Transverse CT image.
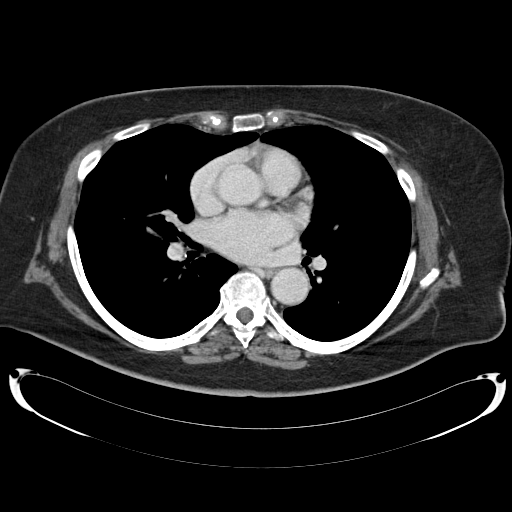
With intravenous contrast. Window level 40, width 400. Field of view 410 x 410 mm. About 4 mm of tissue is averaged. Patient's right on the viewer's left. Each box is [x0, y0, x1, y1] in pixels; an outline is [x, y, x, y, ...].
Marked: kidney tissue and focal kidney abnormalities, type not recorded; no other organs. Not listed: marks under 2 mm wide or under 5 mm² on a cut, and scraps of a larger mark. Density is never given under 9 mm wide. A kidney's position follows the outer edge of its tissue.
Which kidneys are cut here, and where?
This slice is about 18 cm above the level of the kidney and shows no kidney.
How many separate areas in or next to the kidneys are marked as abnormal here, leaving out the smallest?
None.